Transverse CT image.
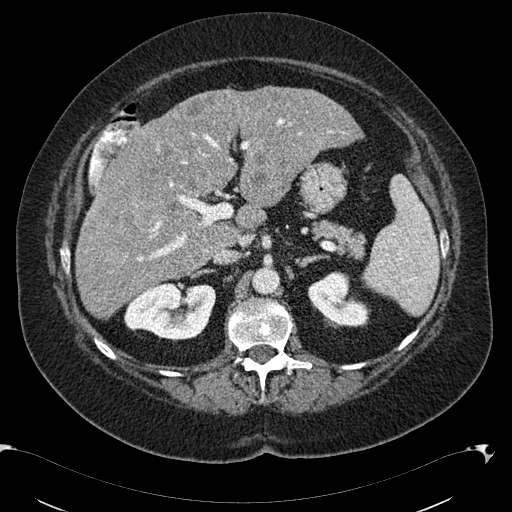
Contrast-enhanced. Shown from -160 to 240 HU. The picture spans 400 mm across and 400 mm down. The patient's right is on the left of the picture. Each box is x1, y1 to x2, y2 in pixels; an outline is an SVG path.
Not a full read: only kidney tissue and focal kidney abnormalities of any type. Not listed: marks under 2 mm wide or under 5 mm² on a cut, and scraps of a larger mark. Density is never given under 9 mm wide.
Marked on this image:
Right kidney tissue: x1=125 y1=283 x2=218 y2=342. Left kidney x1=307 y1=272 x2=368 y2=328, at the level of its upper pole.
No focal abnormality is marked in either kidney on this image.